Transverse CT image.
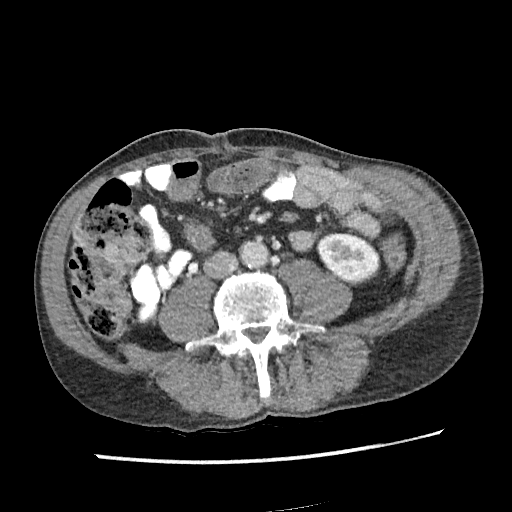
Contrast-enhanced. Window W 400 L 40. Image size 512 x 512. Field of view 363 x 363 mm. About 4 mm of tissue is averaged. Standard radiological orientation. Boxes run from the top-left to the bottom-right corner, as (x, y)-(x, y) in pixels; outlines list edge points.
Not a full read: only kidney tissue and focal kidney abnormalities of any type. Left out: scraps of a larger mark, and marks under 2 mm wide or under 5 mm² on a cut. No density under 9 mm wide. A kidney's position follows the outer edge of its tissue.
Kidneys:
The right kidney is not seen on this cut. The left renal parenchyma is at (315, 232)-(380, 284), cut through its lower pole.
No focal abnormality is marked in the left kidney on this image.